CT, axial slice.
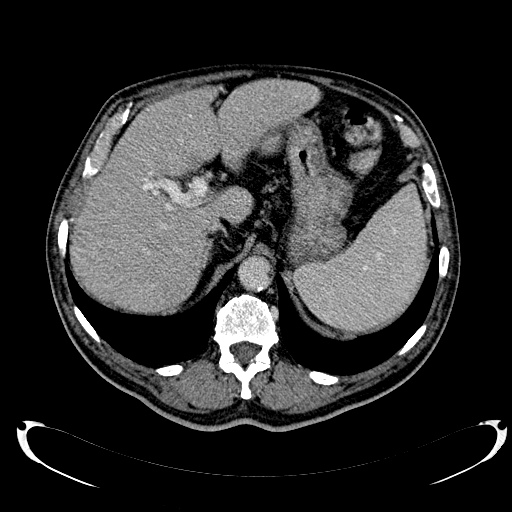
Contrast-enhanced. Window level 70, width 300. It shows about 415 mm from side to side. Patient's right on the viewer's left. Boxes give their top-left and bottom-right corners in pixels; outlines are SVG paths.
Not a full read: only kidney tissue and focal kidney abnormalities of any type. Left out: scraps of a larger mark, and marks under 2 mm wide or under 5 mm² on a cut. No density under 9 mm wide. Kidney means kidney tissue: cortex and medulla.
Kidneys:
The slice lies above the level of the kidneys, by about 3 cm; no kidney tissue is cut.